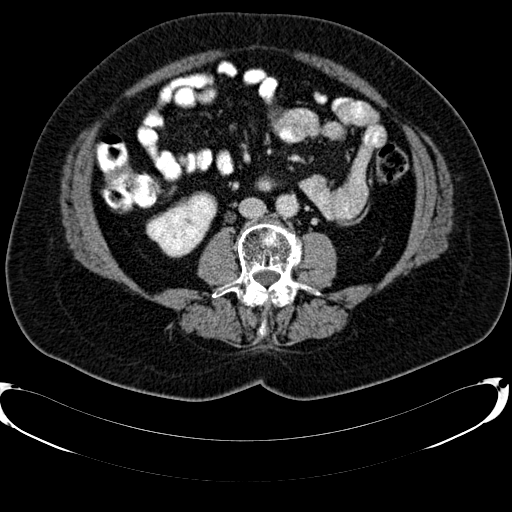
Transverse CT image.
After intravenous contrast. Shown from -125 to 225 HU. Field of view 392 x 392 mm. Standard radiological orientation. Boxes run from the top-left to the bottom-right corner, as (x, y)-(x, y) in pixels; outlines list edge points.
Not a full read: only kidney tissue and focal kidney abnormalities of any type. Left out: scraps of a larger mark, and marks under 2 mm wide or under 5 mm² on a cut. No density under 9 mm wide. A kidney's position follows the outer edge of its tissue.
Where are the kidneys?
Right kidney tissue: outline (199, 193) (206, 193) (214, 199) (216, 204) (216, 213) (211, 220) (204, 236) (196, 246) (182, 256) (169, 255) (153, 238) (147, 234) (147, 225) (168, 210), cut through its lower pole. No left kidney on this image.
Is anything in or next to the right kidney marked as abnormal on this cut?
No. No focal abnormality is marked in the right kidney on this image.
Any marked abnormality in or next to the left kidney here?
No.